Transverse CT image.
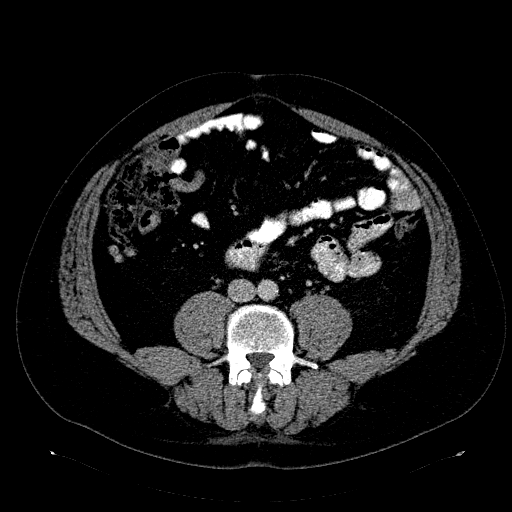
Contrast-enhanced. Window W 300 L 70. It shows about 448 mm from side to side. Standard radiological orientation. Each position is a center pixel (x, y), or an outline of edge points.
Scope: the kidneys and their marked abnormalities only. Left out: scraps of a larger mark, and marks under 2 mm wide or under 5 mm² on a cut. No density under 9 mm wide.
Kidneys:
This slice is less than 3 cm below the level of the kidneys and shows no kidney.